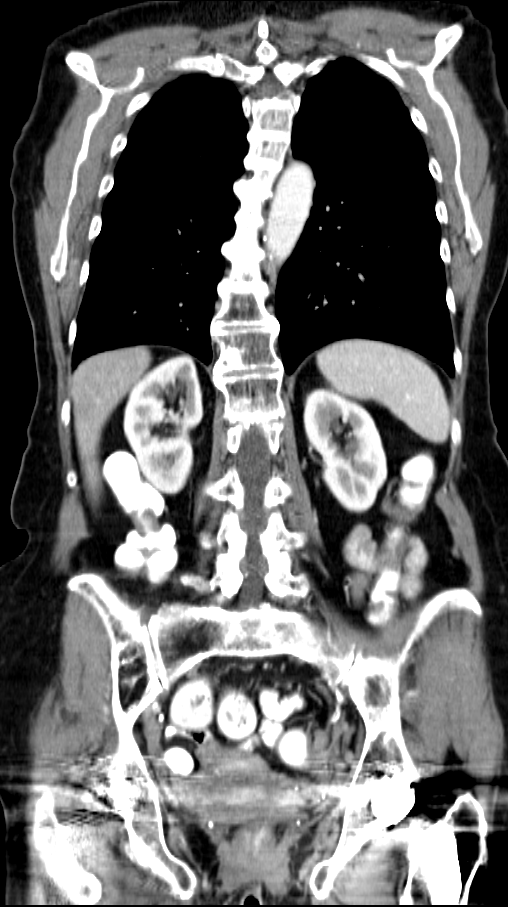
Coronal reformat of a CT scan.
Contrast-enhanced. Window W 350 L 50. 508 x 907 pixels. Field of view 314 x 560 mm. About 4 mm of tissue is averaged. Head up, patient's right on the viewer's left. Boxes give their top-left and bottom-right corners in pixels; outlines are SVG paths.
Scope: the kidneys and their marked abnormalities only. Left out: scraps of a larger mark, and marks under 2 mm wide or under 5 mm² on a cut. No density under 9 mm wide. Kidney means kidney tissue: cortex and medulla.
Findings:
Right kidney x1=122 y1=351 x2=205 y2=495. The left renal parenchyma is at x1=302 y1=387 x2=389 y2=513.
No focal abnormality is marked in either kidney on this image.